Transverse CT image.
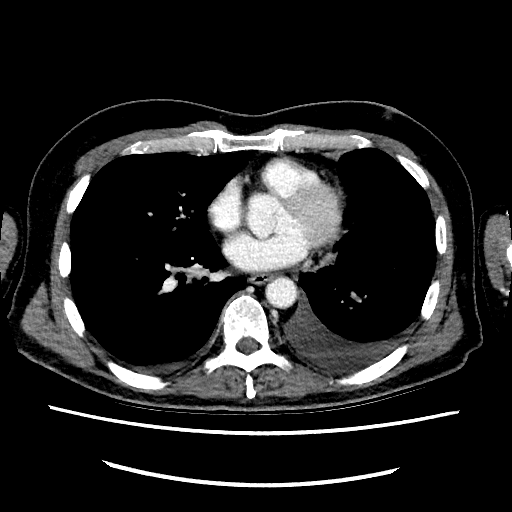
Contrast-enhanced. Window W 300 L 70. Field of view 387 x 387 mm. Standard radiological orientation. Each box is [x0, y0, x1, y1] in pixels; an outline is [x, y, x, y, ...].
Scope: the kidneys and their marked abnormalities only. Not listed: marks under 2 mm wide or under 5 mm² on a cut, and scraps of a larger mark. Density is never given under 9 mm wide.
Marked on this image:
No kidney is on this slice, which lies about 12 cm above the level of the kidney.